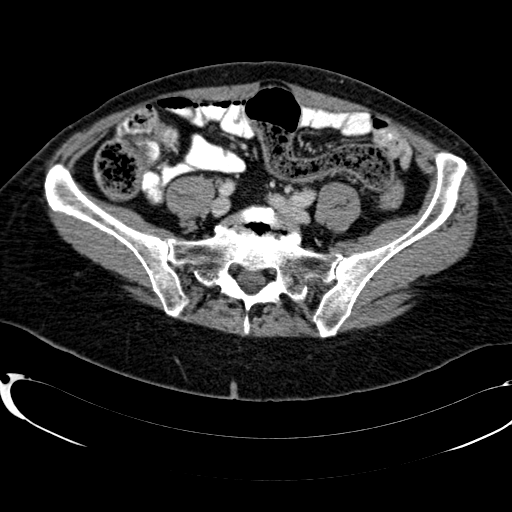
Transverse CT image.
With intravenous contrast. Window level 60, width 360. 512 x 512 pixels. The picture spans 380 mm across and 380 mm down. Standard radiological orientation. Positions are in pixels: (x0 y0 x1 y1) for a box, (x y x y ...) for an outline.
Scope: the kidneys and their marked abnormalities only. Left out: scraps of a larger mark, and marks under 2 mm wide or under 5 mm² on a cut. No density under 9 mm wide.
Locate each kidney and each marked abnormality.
This slice is about 3 cm below the level of the kidneys and shows no kidney.